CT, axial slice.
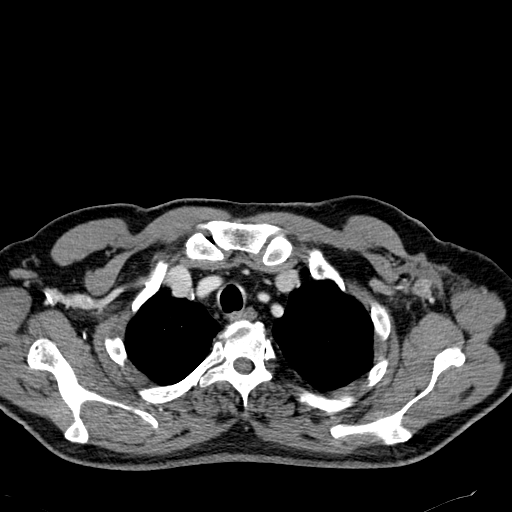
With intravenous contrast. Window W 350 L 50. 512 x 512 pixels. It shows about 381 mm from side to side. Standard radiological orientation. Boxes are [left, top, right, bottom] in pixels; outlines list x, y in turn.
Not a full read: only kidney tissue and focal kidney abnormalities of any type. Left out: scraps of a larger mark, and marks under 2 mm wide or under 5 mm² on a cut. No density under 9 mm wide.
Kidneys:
The slice lies above the level of the kidneys, by roughly 23 cm; no kidney tissue is cut.